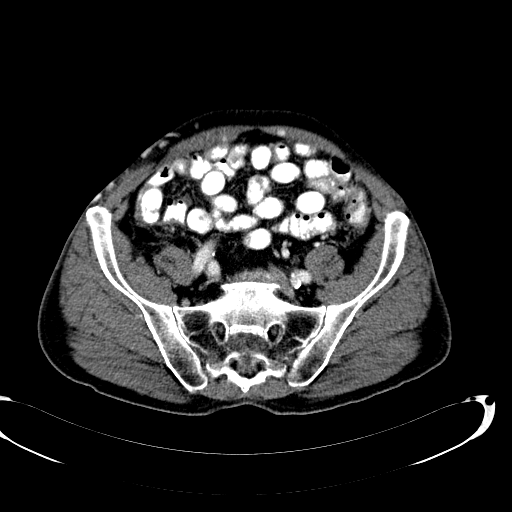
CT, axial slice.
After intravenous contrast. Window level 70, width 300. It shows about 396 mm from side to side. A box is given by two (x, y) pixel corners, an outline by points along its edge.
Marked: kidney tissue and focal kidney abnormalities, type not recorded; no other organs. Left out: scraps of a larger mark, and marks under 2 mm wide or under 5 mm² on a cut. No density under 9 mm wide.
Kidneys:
The slice lies below the level of the kidney, by roughly 7 cm; no kidney tissue is cut.